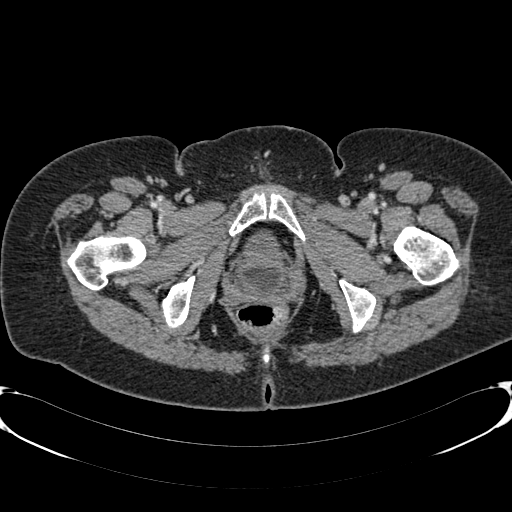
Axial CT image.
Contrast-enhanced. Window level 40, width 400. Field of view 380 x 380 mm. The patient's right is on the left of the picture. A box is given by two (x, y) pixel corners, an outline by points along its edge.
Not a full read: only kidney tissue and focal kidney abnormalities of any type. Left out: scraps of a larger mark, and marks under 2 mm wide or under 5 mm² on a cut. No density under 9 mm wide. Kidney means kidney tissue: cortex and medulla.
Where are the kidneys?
The slice lies below the level of the kidney, by roughly 18 cm; no kidney tissue is cut.
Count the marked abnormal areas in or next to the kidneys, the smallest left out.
None.